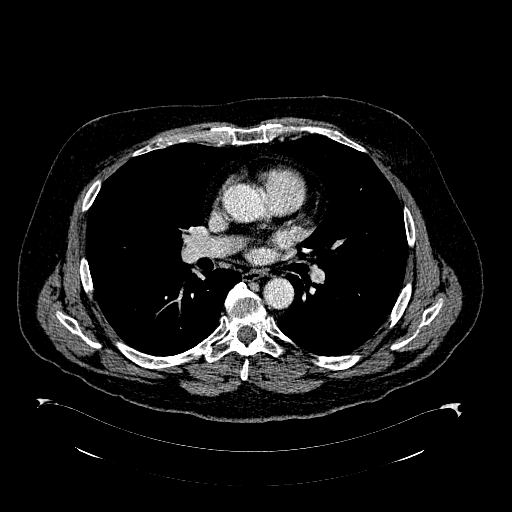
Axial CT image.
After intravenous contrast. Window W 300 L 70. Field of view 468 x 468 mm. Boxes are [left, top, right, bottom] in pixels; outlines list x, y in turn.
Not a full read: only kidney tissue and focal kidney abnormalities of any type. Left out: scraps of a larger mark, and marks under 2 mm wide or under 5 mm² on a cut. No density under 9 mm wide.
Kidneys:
This slice is roughly 13 cm above the level of the kidneys and shows no kidney.